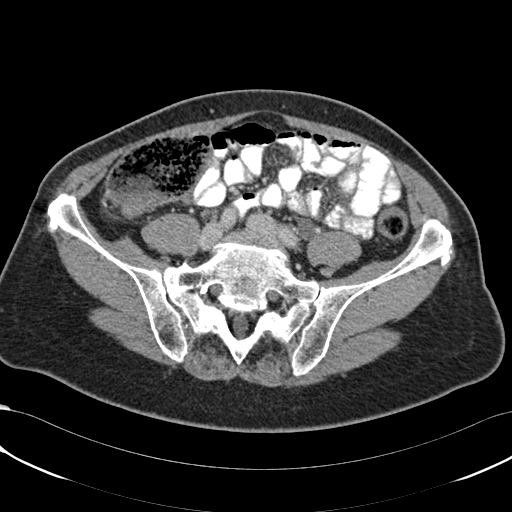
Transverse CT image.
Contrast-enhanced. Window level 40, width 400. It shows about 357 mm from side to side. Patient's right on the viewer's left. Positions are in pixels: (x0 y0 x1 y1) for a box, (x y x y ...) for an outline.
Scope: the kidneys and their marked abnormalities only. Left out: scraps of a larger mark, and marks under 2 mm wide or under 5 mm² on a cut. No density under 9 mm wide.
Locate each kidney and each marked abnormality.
The slice lies below the level of the kidneys, by roughly 3 cm; no kidney tissue is cut.